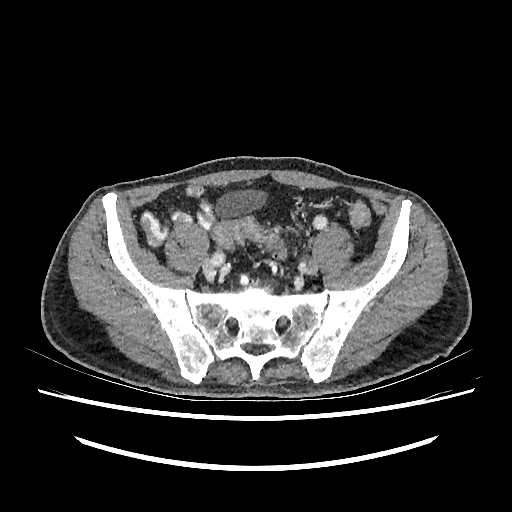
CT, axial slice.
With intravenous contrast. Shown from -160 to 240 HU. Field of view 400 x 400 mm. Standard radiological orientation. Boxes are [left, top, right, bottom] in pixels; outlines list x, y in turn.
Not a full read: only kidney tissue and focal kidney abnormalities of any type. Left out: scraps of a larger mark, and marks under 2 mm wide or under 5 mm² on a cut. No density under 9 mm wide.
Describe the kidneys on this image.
No kidney is on this slice, which lies roughly 9 cm below the level of the kidneys.